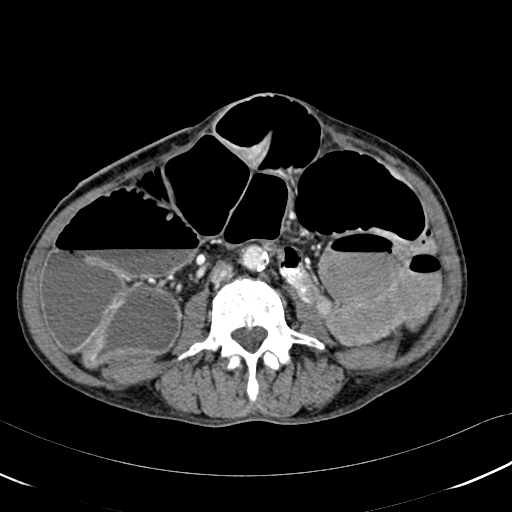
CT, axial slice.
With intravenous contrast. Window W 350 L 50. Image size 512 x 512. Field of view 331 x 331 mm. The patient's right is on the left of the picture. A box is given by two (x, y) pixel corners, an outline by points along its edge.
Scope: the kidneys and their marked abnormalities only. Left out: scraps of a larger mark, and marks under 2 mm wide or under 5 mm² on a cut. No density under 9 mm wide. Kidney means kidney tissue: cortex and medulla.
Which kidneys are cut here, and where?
The slice lies below the level of the kidneys, by roughly 3 cm; no kidney tissue is cut.
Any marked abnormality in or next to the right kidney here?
No.
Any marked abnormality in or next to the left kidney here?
No.